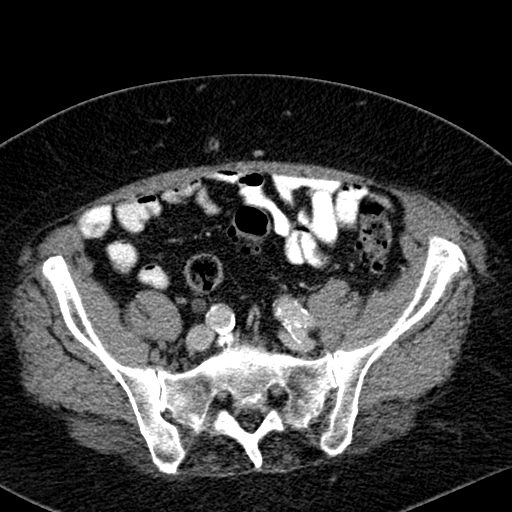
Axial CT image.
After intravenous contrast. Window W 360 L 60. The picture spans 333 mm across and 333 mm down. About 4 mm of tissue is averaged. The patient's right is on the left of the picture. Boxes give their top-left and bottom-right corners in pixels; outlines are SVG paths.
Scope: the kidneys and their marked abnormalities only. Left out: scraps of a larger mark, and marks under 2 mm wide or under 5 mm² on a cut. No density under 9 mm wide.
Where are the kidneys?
The slice lies below the level of the kidneys, by roughly 7 cm; no kidney tissue is cut.
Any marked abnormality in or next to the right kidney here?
No.
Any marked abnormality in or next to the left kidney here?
No.